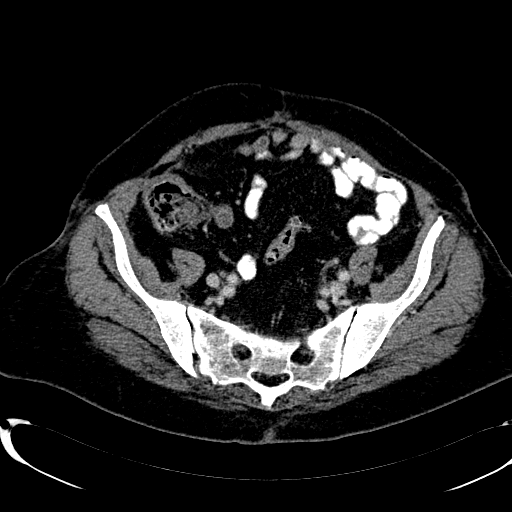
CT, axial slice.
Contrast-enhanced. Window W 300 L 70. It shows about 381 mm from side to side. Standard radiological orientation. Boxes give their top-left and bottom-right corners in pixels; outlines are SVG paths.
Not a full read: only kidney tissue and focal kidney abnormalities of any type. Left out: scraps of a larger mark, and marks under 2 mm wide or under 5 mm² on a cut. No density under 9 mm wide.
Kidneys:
No kidney is on this slice, which lies about 7 cm below the level of the kidneys.